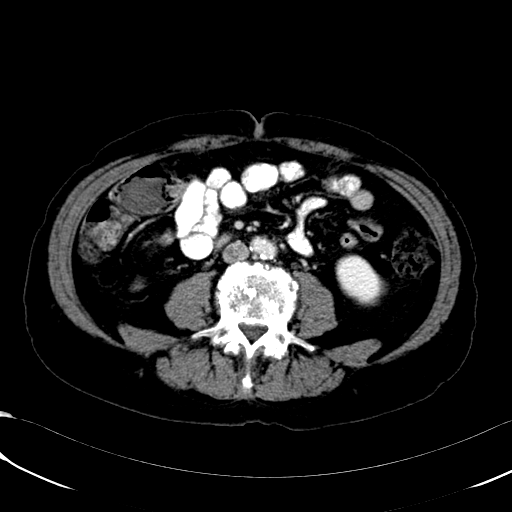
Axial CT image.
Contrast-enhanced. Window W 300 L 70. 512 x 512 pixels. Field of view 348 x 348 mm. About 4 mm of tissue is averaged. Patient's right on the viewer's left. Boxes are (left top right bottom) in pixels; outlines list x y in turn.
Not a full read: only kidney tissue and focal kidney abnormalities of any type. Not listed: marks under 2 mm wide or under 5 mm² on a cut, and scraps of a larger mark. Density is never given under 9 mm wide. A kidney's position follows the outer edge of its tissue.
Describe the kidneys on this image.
No right kidney on this image. The left renal parenchyma is at (335 255 385 305), cut through its lower pole.
No focal abnormality is recorded in the left kidney on this cut.